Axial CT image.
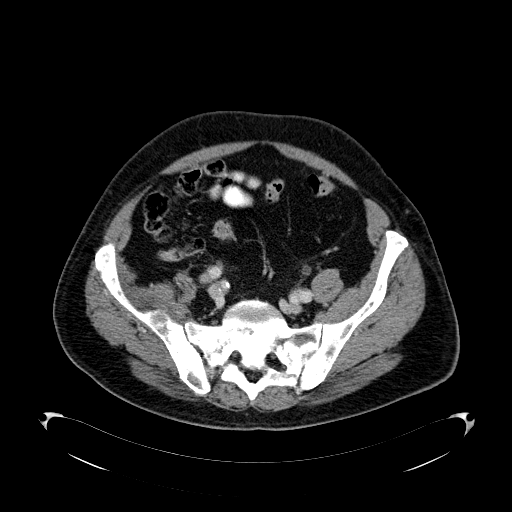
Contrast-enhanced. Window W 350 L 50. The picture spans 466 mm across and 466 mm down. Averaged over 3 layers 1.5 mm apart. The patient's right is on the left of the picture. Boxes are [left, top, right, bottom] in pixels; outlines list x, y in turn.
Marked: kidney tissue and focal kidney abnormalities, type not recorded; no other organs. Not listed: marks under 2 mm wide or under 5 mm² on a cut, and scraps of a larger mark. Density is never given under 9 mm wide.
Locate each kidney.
This slice is about 11 cm below the level of the kidneys and shows no kidney.
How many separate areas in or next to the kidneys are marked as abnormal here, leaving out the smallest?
None.